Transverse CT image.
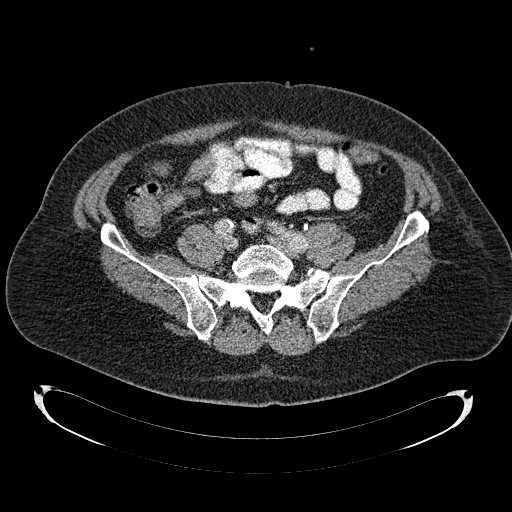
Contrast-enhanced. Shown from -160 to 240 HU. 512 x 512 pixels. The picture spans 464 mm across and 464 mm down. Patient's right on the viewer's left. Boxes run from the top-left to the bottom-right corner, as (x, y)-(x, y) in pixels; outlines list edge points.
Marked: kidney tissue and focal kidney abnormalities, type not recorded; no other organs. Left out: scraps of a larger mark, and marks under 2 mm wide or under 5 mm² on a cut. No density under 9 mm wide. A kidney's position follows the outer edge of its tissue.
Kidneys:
No kidney is on this slice, which lies about 7 cm below the level of the kidneys.